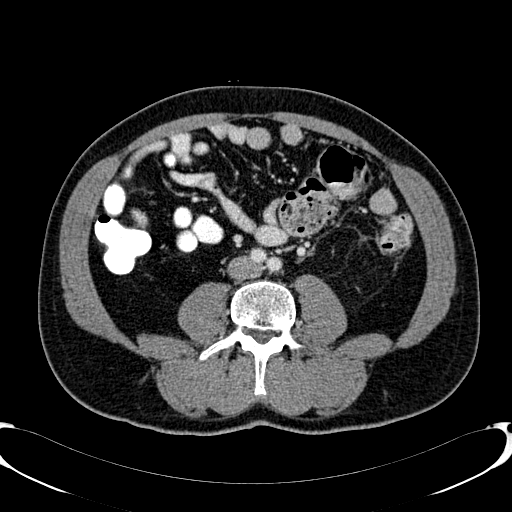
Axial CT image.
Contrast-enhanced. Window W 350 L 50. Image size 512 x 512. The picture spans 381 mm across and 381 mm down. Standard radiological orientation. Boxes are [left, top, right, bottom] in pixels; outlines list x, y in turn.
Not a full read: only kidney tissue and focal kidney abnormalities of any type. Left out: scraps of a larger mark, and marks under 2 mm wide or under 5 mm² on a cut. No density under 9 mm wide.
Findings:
No kidney is on this slice, which lies less than 3 cm below the level of the kidneys.